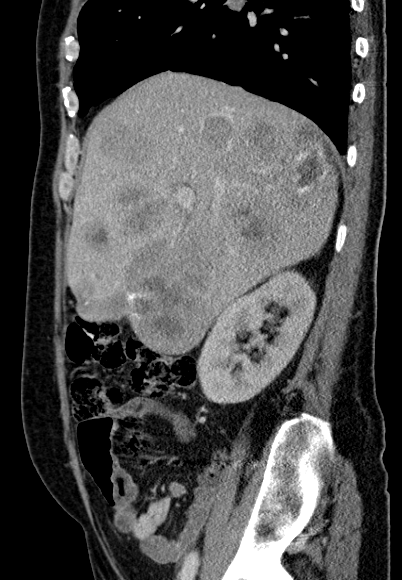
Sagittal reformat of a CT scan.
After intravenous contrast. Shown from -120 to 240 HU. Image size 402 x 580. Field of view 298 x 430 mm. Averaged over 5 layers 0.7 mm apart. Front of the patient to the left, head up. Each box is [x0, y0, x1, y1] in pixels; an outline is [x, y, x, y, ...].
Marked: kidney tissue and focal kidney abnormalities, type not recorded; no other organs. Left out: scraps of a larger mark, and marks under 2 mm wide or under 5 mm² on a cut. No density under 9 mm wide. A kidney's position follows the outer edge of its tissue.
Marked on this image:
Right kidney tissue: outline [290, 272, 296, 272, 303, 275, 316, 297, 316, 305, 314, 307, 313, 316, 307, 333, 292, 359, 282, 372, 253, 398, 241, 403, 232, 404, 221, 403, 212, 400, 202, 387, 199, 374, 199, 362, 201, 351, 210, 338, 214, 324, 220, 318, 221, 312, 230, 303, 256, 290, 274, 278, 284, 273].
The right kidney shows no marked lesion here.